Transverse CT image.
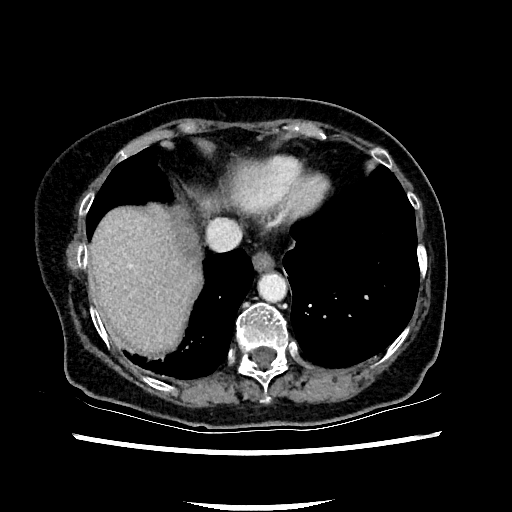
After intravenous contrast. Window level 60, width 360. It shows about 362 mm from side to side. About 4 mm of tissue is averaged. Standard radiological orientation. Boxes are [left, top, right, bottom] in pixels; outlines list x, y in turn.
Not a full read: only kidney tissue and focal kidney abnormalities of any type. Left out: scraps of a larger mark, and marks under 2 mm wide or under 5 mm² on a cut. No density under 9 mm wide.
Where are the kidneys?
The slice lies above the level of the kidneys, by about 6 cm; no kidney tissue is cut.
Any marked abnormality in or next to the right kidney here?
No.
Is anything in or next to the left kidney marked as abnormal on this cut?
No.